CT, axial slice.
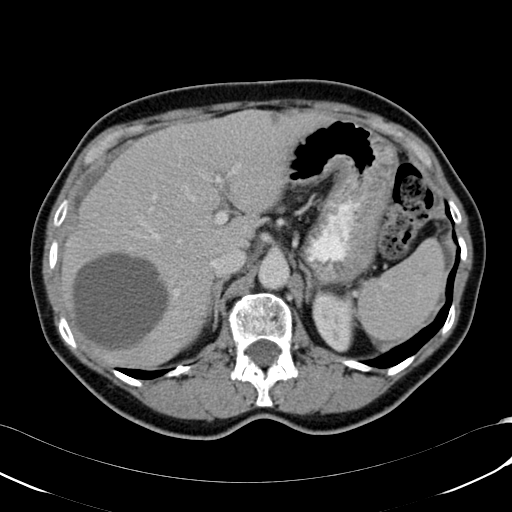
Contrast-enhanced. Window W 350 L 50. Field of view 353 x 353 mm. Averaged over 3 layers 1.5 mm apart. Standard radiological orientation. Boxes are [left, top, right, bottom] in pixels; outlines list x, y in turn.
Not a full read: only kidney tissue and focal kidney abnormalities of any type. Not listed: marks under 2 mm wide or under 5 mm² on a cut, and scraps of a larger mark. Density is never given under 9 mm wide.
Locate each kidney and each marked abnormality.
This cut lies at the very end of the right kidney. Left kidney [312, 292, 354, 354], at the level of its upper pole.
The left kidney shows no marked lesion here.